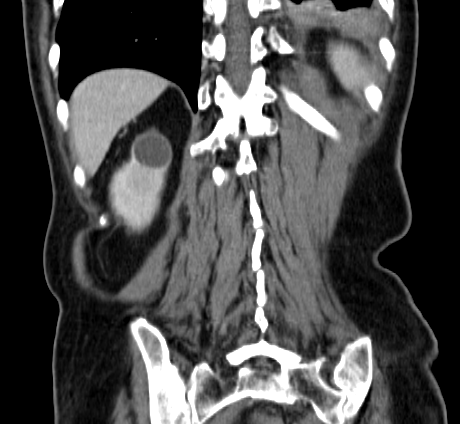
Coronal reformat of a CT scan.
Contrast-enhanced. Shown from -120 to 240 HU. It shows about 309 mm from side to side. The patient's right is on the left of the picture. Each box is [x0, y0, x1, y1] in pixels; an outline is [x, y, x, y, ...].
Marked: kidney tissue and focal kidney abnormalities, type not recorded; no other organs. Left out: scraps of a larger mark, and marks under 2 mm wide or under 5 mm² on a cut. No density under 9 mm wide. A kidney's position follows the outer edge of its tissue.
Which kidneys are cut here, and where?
Right kidney tissue: outline [134, 152, 137, 159, 143, 165, 147, 165, 150, 167, 159, 167, 169, 164, 159, 198, 158, 209, 148, 225, 144, 229, 136, 232, 132, 232, 132, 228, 126, 227, 124, 220, 120, 215, 115, 216, 111, 199, 111, 184, 113, 179, 121, 166, 127, 163]. The left kidney is not seen on this cut.
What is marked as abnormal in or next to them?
The right kidney has an abnormality of 8 by 6 mm, lateral part, at [114, 214, 126, 227].
Abnormality of the right kidney, at [126, 227, 133, 232]; only its edge is cut here.
Abnormality of the right kidney, medial upper pole, 29 by 26 mm, at [133, 128, 174, 168]; about 15 HU inside, close to water in density, hypodense to the adjacent parenchyma (120 HU).